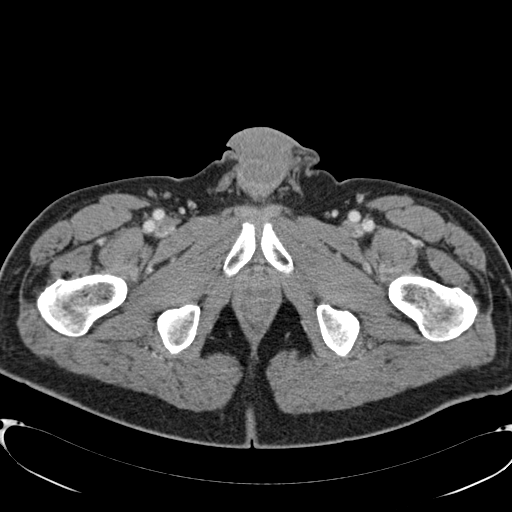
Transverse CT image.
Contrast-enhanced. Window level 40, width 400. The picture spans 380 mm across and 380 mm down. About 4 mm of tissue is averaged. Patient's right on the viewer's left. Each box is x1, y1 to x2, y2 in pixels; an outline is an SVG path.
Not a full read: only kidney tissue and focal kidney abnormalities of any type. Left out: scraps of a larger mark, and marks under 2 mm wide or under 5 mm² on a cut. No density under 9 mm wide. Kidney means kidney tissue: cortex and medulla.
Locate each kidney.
This slice is about 22 cm below the level of the kidney and shows no kidney.
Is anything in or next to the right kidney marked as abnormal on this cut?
No.
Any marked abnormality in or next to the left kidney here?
No.